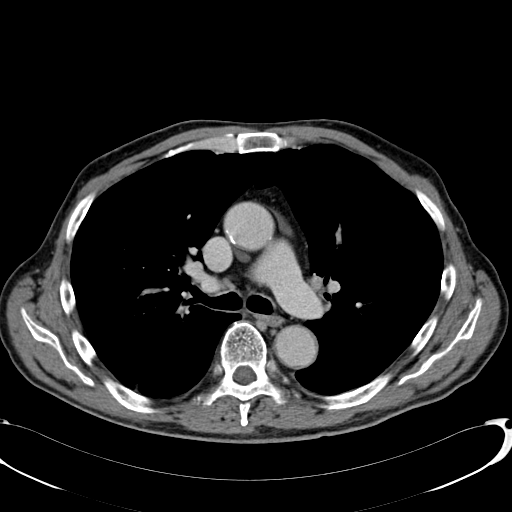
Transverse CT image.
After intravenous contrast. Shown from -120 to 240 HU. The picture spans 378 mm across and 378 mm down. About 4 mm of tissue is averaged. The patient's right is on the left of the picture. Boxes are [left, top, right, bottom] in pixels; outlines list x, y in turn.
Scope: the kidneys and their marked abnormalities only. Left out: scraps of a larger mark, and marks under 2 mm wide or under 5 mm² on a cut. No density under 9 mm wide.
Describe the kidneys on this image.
The slice lies above the level of the kidneys, by roughly 19 cm; no kidney tissue is cut.